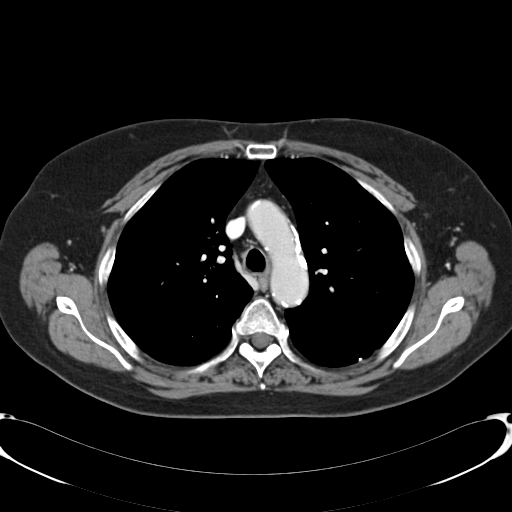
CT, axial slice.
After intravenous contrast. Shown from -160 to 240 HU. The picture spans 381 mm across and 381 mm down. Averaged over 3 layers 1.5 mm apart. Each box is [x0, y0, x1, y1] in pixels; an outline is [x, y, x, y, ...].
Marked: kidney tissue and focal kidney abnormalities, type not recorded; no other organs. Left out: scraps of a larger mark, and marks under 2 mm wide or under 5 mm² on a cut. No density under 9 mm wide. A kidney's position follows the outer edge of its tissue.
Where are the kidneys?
This slice is about 18 cm above the level of the kidney and shows no kidney.
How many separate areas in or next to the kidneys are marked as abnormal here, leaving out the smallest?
None.